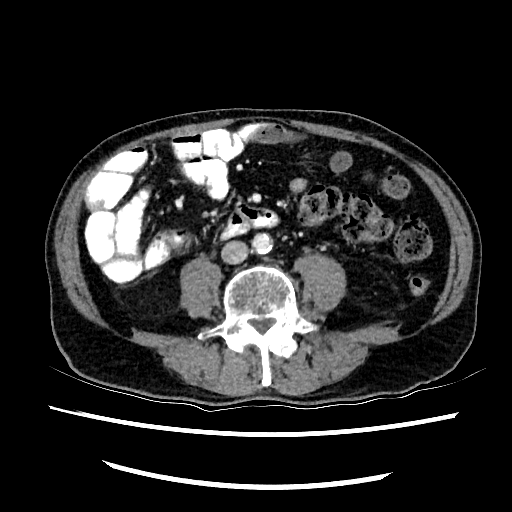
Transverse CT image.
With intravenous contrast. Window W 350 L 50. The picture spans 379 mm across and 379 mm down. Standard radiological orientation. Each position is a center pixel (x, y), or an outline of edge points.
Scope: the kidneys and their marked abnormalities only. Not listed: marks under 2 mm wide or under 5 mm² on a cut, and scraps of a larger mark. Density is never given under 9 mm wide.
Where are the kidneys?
The slice lies below the level of the kidneys, by less than 3 cm; no kidney tissue is cut.
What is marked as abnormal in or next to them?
None.